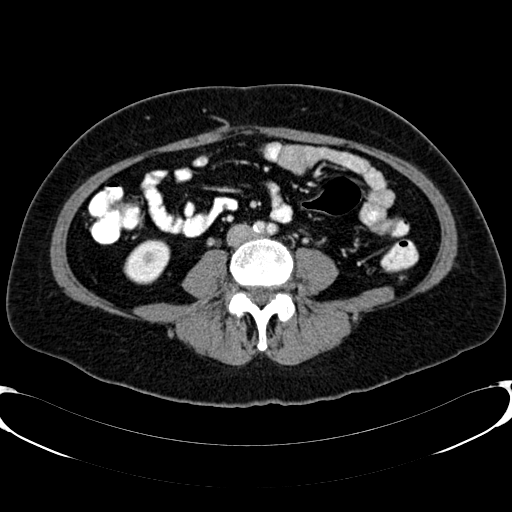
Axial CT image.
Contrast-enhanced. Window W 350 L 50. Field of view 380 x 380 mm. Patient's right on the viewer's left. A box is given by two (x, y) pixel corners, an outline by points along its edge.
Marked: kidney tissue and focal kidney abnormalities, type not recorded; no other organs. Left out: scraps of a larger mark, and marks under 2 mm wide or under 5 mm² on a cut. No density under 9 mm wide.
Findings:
Right kidney tissue: outline (153, 239) (163, 240) (166, 243) (169, 249) (169, 261) (158, 279) (147, 283) (137, 282) (131, 279) (126, 272) (127, 259) (137, 247), cut through its lower third. The left kidney is not seen on this cut.
No focal abnormality is recorded in the right kidney on this cut.